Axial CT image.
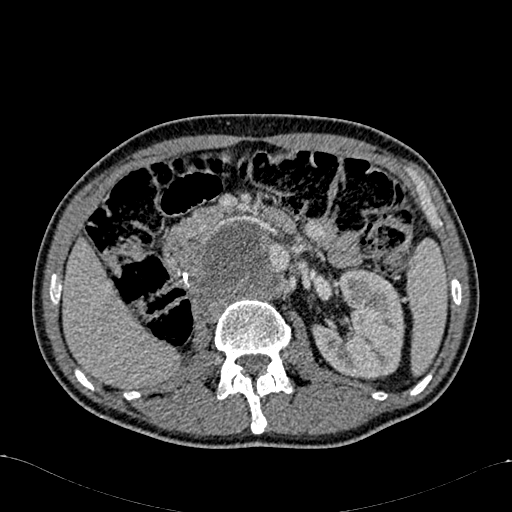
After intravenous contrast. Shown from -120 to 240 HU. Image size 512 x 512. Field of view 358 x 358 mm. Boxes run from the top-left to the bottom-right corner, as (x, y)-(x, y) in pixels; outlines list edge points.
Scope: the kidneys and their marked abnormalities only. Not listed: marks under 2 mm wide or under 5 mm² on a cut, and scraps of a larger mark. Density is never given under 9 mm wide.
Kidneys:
There is no right kidney. Left kidney tissue: (310, 268)-(407, 381), cut through its interpolar region.
No focal abnormality is marked in the left kidney on this image.